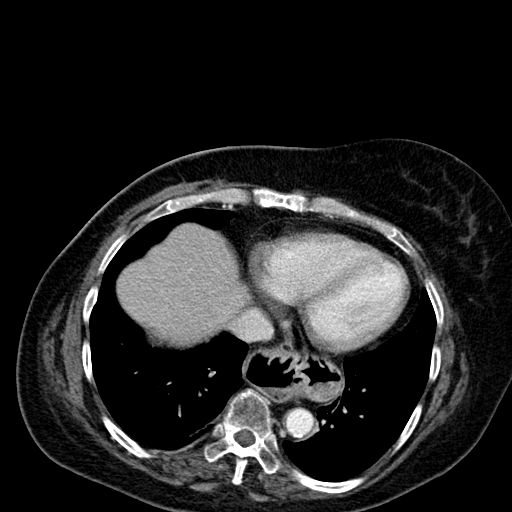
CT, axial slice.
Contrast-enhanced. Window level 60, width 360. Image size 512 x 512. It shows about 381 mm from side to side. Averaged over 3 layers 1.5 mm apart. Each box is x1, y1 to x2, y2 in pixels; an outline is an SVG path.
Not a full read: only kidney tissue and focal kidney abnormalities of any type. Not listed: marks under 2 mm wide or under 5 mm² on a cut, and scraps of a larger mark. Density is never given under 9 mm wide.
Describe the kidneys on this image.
The slice lies above the level of the kidneys, by about 5 cm; no kidney tissue is cut.